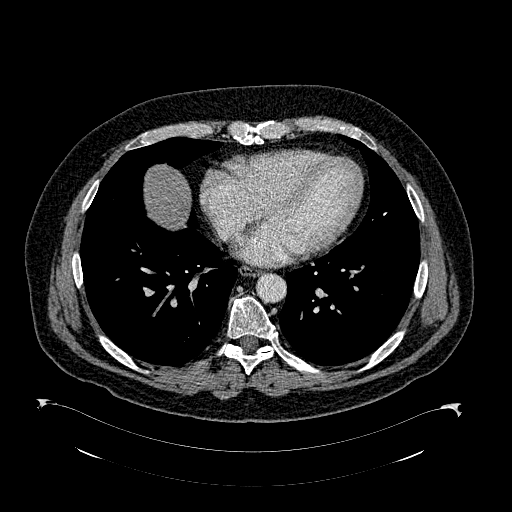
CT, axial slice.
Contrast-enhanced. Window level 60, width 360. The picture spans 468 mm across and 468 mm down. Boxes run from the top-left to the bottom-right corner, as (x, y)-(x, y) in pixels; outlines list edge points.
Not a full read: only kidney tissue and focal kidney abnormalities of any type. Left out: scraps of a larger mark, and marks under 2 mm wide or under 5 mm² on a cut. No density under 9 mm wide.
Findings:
No kidney is on this slice, which lies roughly 9 cm above the level of the kidneys.